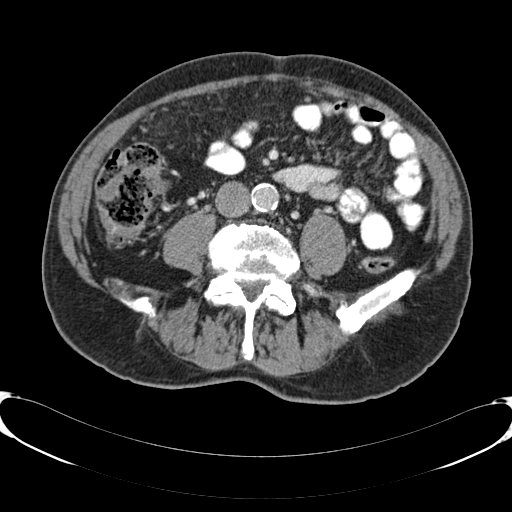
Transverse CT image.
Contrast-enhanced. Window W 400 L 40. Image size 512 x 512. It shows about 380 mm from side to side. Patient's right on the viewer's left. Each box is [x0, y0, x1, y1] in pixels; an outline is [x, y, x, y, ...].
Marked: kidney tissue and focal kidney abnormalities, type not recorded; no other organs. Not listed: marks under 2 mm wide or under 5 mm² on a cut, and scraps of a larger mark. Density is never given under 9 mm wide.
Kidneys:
No kidney is on this slice, which lies less than 3 cm below the level of the kidneys.